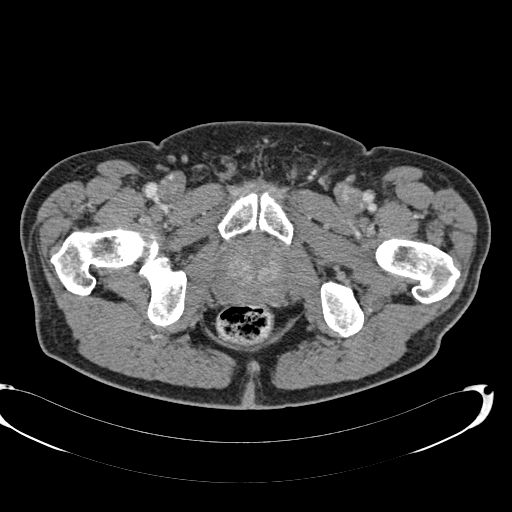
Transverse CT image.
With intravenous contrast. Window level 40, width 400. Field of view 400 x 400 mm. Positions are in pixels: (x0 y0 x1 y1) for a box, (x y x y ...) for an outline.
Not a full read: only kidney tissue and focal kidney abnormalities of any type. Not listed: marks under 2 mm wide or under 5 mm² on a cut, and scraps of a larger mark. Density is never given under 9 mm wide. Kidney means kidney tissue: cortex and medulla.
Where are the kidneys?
The slice lies below the level of the kidney, by roughly 19 cm; no kidney tissue is cut.
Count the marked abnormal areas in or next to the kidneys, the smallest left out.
None.